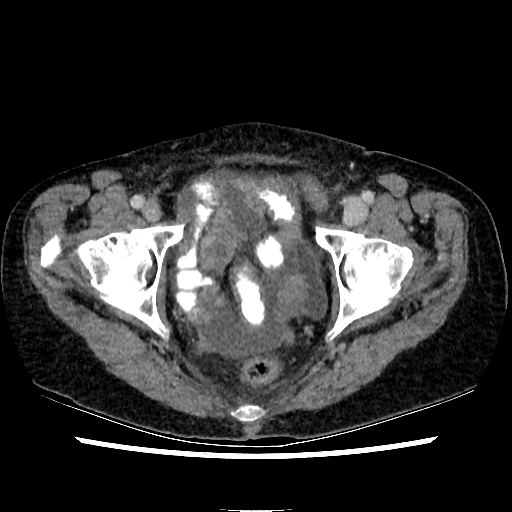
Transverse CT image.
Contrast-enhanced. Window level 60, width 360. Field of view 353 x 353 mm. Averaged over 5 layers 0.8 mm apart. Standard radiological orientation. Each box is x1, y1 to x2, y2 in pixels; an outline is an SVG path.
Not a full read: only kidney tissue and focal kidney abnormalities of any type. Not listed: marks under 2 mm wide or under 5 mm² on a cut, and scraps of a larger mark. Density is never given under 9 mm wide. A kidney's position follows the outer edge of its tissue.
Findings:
This slice is roughly 15 cm below the level of the kidneys and shows no kidney.